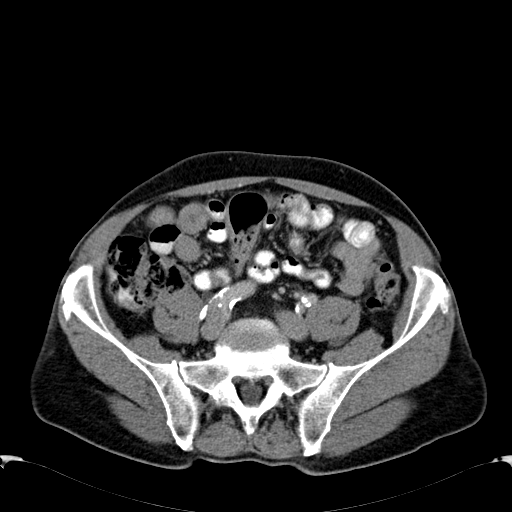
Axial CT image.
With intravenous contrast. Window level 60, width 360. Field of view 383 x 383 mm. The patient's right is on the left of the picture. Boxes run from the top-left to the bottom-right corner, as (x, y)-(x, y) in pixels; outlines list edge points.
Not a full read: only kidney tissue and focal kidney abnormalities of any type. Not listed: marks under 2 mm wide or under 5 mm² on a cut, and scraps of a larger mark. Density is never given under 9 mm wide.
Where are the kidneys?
This slice is about 7 cm below the level of the kidneys and shows no kidney.
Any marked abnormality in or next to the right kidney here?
No.
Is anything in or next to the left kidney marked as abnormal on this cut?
No.